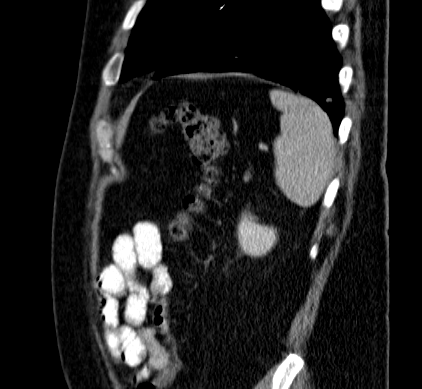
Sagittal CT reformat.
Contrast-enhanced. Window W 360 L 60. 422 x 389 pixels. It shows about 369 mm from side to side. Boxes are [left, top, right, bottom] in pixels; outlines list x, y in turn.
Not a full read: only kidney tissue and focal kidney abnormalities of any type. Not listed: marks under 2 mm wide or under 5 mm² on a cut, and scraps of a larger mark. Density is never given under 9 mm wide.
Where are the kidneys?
Left kidney [236, 217, 279, 259].
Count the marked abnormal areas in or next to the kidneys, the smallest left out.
None to list on this cut.